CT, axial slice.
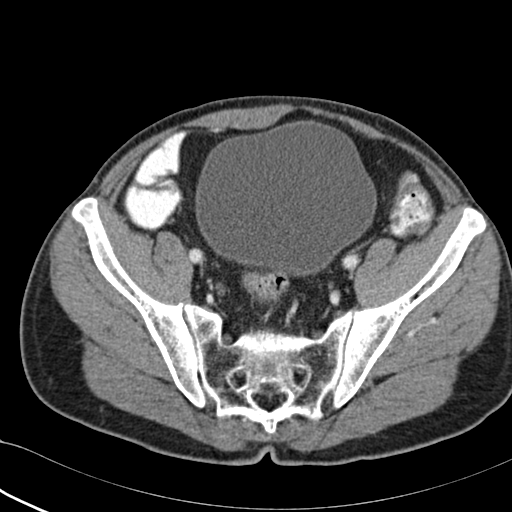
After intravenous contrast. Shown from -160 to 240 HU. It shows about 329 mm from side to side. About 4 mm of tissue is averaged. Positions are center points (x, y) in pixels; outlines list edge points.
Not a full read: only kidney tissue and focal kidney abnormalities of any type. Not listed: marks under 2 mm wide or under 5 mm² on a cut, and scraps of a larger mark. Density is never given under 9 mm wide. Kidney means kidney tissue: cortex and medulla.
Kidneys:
No kidney is on this slice, which lies about 10 cm below the level of the kidney.